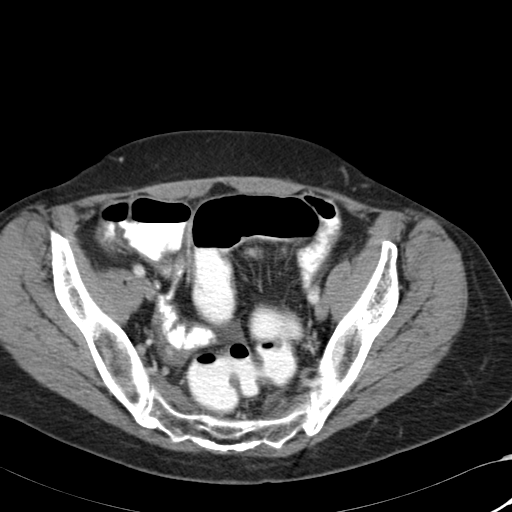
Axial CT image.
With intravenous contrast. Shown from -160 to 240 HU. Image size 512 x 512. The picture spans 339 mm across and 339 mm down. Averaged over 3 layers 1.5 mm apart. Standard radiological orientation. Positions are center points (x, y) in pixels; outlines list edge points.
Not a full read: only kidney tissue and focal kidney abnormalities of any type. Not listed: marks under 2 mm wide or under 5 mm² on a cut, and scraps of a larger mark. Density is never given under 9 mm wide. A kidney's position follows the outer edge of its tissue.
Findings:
No kidney is on this slice, which lies roughly 11 cm below the level of the kidney.